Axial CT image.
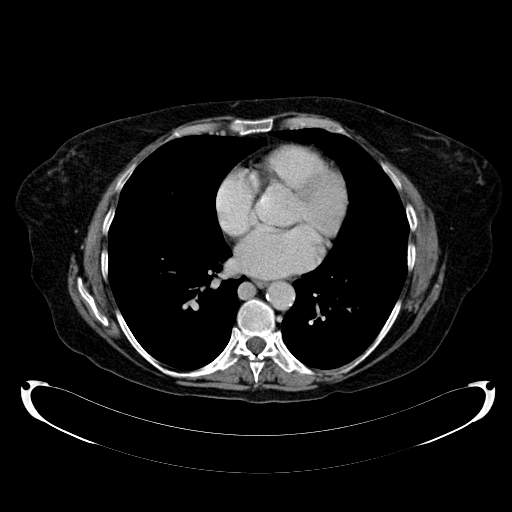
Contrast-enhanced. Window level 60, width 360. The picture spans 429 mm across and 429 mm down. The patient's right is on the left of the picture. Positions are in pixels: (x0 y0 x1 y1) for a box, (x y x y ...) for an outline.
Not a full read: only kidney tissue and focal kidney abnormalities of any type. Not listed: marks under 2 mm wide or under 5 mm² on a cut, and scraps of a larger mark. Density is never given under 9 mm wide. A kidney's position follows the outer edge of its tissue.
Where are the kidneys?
No kidney is on this slice, which lies about 10 cm above the level of the kidney.
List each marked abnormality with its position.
None.